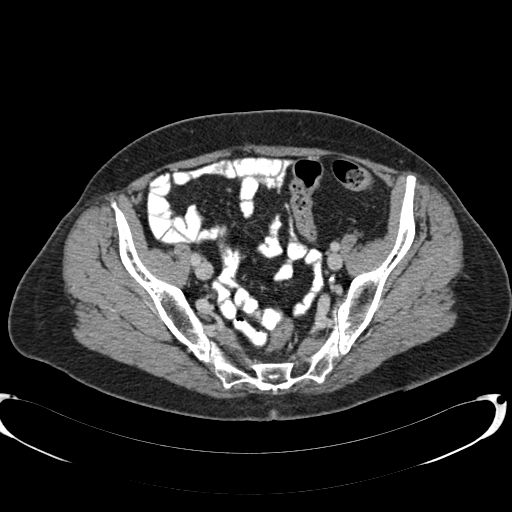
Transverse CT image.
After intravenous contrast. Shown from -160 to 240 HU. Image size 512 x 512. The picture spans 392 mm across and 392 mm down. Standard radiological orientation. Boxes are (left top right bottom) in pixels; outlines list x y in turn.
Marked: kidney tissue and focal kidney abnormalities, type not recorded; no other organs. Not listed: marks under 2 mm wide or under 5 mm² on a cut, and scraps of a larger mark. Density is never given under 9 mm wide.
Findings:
This slice is roughly 10 cm below the level of the kidneys and shows no kidney.